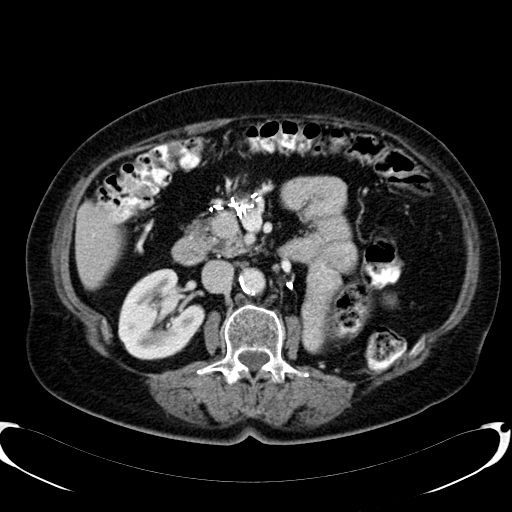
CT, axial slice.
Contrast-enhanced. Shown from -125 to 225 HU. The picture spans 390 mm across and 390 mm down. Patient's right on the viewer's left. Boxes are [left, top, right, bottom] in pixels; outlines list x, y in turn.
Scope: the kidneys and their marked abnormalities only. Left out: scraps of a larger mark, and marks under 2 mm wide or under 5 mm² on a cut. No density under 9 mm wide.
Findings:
Right kidney [117, 267, 207, 360]; the slice crosses its interpolar region. The left kidney is absent.